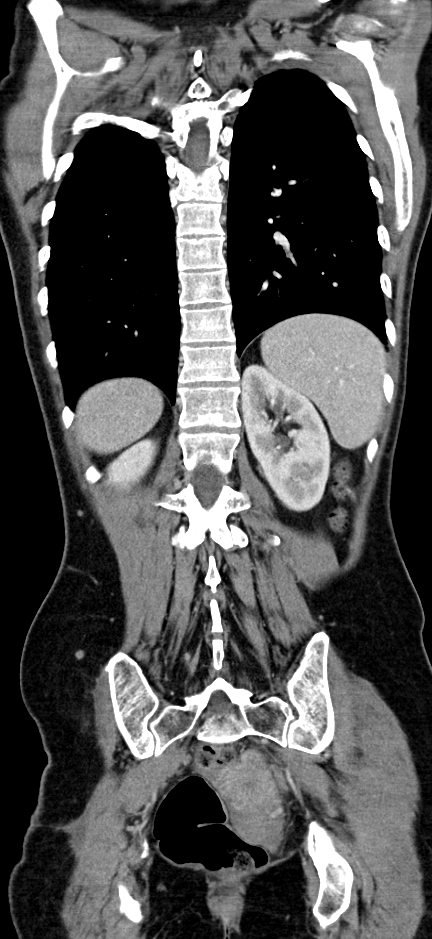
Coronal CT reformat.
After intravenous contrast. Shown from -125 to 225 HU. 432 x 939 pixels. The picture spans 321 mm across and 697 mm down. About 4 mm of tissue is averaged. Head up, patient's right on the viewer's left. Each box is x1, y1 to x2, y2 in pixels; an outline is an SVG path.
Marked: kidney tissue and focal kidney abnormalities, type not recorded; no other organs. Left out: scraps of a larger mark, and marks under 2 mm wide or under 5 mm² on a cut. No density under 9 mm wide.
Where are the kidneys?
Right kidney tissue: x1=104 y1=438 x2=158 y2=486. Left kidney tissue: x1=240 y1=363 x2=332 y2=513.
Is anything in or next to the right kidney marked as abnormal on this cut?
No. No focal abnormality is marked in the right kidney on this image.
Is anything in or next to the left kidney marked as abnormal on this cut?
No. No focal abnormality is marked in the left kidney on this image.